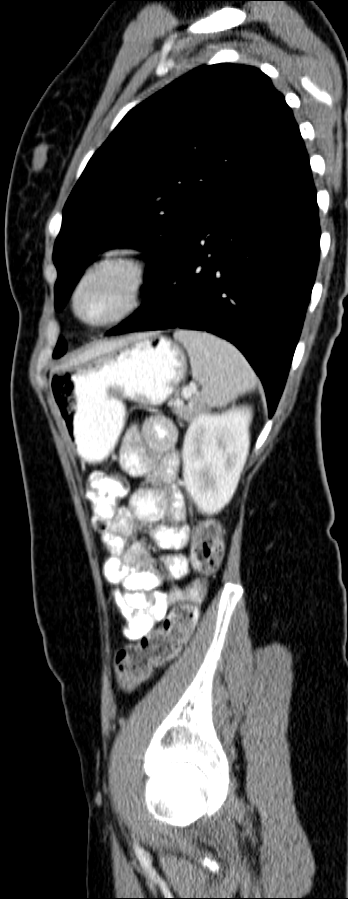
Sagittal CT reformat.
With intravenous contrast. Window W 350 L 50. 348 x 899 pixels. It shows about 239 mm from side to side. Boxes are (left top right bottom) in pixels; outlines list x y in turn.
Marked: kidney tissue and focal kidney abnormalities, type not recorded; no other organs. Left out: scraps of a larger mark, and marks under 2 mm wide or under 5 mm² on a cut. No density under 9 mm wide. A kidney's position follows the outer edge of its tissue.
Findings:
Left kidney tissue: (181 402 252 516).
No focal abnormality is recorded in the left kidney on this cut.